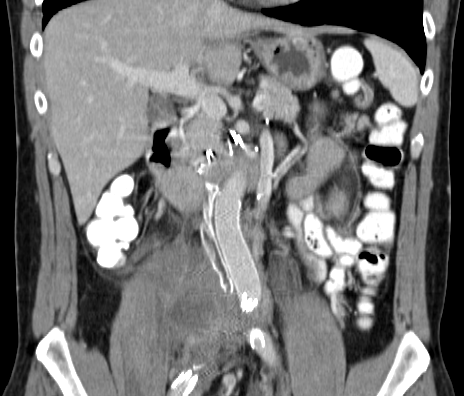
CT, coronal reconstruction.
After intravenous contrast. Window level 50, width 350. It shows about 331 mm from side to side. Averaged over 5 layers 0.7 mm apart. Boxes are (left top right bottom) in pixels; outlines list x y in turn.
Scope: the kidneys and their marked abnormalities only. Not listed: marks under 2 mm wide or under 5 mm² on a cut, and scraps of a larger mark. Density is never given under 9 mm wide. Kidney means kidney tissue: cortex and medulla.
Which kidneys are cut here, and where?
No right kidney on this image. Left kidney (327 186 351 218).
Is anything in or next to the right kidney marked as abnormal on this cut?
No.
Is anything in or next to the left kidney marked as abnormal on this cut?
No. No focal abnormality is marked in the left kidney on this image.